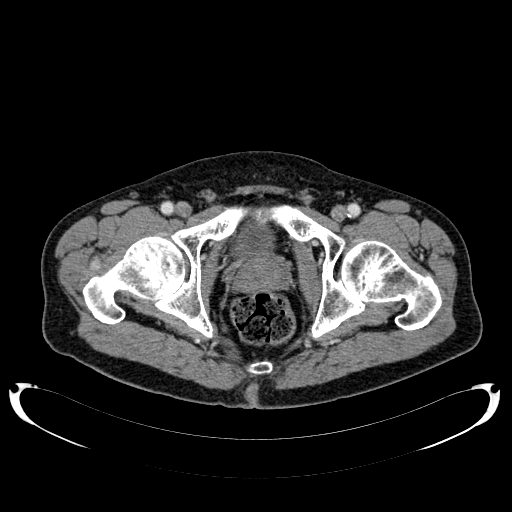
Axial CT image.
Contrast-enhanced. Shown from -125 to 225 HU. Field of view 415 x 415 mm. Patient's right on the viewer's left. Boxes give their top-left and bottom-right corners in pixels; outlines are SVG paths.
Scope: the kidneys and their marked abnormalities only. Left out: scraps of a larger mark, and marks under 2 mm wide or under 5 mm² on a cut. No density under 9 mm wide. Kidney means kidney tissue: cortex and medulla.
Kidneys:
This slice is about 19 cm below the level of the kidneys and shows no kidney.